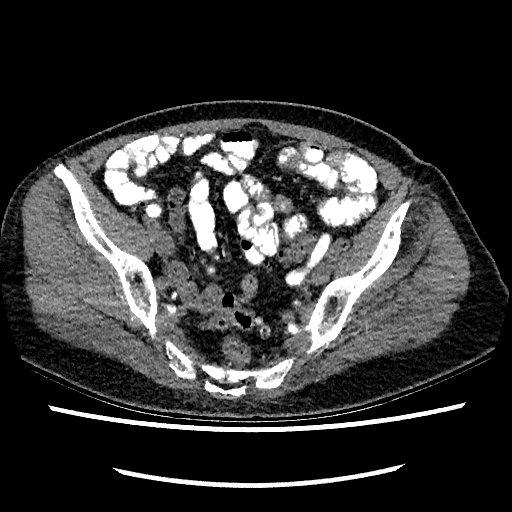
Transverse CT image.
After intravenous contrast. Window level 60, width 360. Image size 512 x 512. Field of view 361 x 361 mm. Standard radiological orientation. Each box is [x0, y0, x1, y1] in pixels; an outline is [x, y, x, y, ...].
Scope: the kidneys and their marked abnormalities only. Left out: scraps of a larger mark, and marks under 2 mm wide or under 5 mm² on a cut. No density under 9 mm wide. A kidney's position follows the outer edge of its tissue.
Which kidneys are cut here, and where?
The slice lies below the level of the kidneys, by about 7 cm; no kidney tissue is cut.
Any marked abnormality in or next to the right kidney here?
No.
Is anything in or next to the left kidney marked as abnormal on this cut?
No.